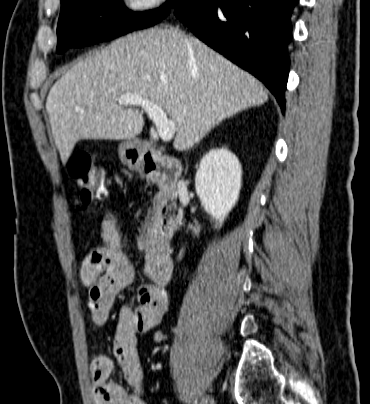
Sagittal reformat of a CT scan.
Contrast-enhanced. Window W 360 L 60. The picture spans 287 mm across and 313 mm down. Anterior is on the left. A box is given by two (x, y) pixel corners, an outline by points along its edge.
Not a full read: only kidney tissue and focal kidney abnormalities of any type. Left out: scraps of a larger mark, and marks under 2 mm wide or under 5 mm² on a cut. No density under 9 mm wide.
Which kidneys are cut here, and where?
Right kidney tissue: outline (216, 147) (224, 147) (230, 151) (234, 155) (241, 170) (241, 180) (236, 201) (234, 205) (228, 210) (227, 215) (221, 221) (214, 220) (207, 213) (202, 205) (202, 202) (195, 188) (195, 176) (200, 162) (207, 153).
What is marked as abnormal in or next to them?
No focal abnormality is marked in the right kidney on this image.